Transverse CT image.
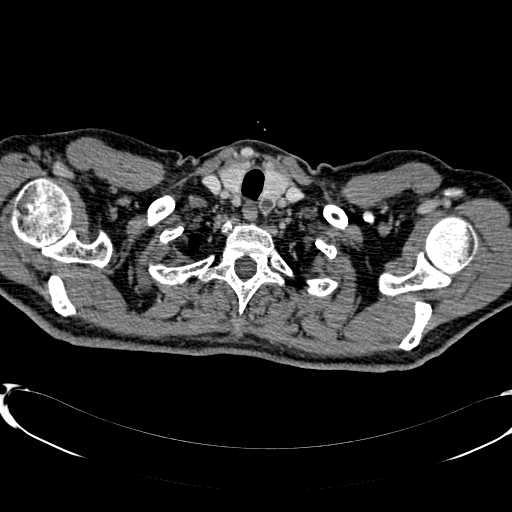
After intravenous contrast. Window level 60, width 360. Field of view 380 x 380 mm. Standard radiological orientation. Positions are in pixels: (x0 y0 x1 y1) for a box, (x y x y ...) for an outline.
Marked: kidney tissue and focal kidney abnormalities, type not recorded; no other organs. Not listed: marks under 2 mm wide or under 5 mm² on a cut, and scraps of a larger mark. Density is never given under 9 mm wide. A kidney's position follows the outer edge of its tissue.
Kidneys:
No kidney is on this slice, which lies roughly 31 cm above the level of the kidney.